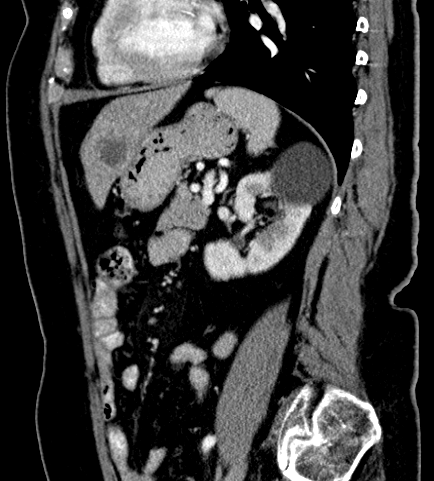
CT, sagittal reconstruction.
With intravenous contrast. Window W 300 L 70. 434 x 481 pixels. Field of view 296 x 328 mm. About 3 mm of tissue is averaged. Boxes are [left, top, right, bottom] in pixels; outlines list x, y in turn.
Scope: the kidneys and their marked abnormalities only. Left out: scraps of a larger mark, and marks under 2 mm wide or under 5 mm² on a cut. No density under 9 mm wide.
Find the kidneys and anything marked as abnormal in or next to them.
Left kidney tissue: in two parts, outline [275, 198, 293, 205, 312, 203, 309, 217, 306, 220, 301, 233, 291, 249, 273, 267, 262, 272, 246, 273, 244, 275, 234, 276, 228, 279, 214, 278, 209, 273, 204, 263, 204, 252, 207, 245, 209, 243, 220, 240, 227, 241, 231, 244, 242, 258, 245, 258, 248, 254, 249, 247, 252, 243, 253, 238, 259, 232, 264, 230, 280, 215, 278, 206, 271, 202] and outline [273, 168, 274, 172, 270, 182, 270, 189, 272, 196, 261, 195, 253, 198, 254, 211, 252, 215, 252, 221, 251, 224, 245, 224, 241, 221, 235, 206, 236, 189, 239, 183, 248, 175, 262, 174].
Left renal focal lesion, at [253, 257, 258, 265]; seen only at its margin on this cut.
The left kidney has a focal lesion of 4.6 x 4.0 cm, posterior part, outline [302, 142, 309, 142, 319, 146, 331, 162, 333, 181, 327, 194, 319, 201, 303, 205, 291, 205, 279, 200, 272, 195, 270, 191, 270, 179, 277, 160, 290, 147]; about 10 HU inside, near water density, darker than the nearby kidney tissue (about 115 HU).